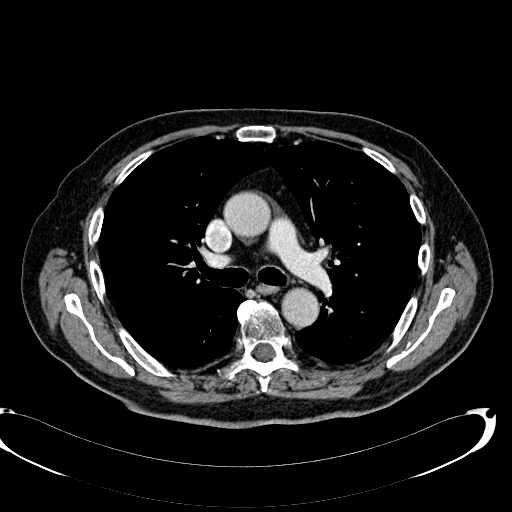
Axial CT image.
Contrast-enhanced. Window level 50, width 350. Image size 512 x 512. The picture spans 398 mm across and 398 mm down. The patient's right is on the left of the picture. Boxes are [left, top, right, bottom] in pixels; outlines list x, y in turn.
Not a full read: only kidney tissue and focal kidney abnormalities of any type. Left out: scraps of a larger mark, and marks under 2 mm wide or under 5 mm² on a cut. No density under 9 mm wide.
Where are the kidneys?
The slice lies above the level of the kidneys, by about 16 cm; no kidney tissue is cut.
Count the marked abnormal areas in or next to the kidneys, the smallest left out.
None.